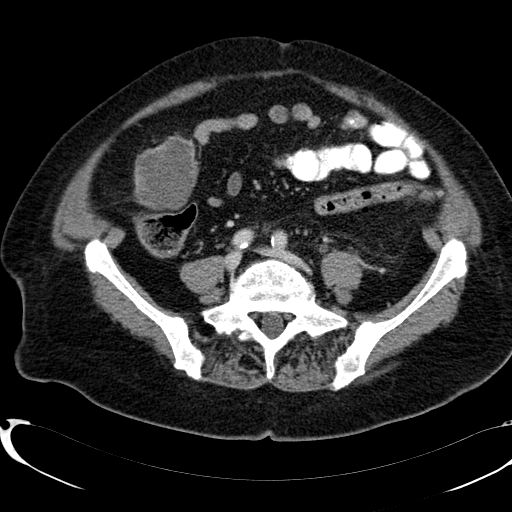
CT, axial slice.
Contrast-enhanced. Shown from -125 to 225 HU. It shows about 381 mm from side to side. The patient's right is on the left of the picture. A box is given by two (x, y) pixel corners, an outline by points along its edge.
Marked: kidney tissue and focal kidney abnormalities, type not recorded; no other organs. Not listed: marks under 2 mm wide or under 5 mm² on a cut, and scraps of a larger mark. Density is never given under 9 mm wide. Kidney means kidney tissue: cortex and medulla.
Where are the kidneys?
No kidney is on this slice, which lies about 3 cm below the level of the kidneys.
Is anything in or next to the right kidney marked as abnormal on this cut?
No.
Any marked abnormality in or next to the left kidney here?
No.